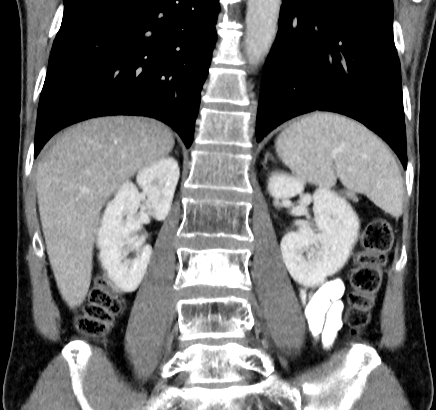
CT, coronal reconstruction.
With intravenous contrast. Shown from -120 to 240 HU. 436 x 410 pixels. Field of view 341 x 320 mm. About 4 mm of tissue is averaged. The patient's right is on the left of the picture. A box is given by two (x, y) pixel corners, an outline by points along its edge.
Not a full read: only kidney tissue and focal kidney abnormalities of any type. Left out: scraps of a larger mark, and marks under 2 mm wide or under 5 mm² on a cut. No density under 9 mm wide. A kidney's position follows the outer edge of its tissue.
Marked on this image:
Right kidney tissue: in two parts, outline (127, 181) (136, 183) (138, 185) (139, 205) (135, 213) (135, 217) (141, 227) (135, 231) (131, 231) (129, 234) (136, 242) (148, 244) (152, 250) (148, 259) (147, 269) (141, 283) (133, 292) (119, 291) (111, 287) (109, 284) (106, 270) (99, 259) (98, 232) (103, 221) (103, 216) (108, 210) (107, 207) (110, 206) (110, 202) (117, 196) (117, 190) (123, 183) and outline (165, 159) (174, 160) (180, 169) (180, 174) (177, 186) (170, 201) (168, 215) (164, 220) (157, 220) (154, 209) (148, 206) (149, 197) (139, 185) (139, 175) (148, 166). Left kidney tissue: in two parts, outline (273, 174) (289, 175) (294, 177) (297, 180) (302, 181) (304, 184) (302, 193) (285, 199) (275, 198) (268, 190) (270, 177) and outline (320, 188) (336, 193) (348, 203) (359, 220) (360, 227) (358, 231) (358, 238) (345, 263) (335, 273) (331, 274) (324, 282) (319, 283) (317, 285) (306, 285) (296, 280) (284, 263) (281, 251) (281, 243) (288, 233) (301, 231) (317, 232) (320, 230) (316, 224) (313, 212) (313, 193).
No focal abnormality is marked in either kidney on this image.